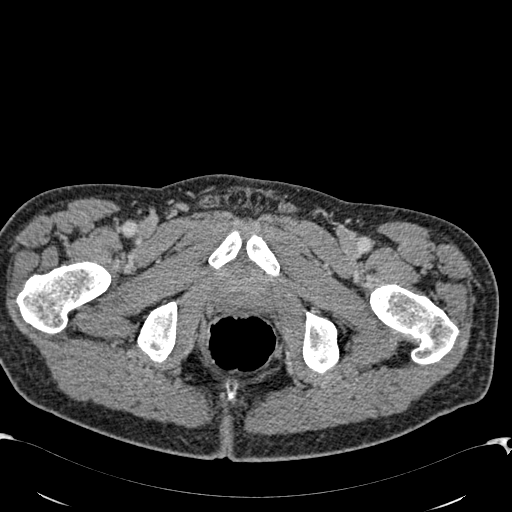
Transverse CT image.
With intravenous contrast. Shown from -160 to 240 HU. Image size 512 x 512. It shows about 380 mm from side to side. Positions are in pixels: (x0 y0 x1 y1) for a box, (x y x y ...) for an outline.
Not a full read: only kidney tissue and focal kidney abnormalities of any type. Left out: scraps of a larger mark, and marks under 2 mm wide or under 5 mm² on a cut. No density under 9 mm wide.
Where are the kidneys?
This slice is about 13 cm below the level of the kidneys and shows no kidney.
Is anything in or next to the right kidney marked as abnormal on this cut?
No.
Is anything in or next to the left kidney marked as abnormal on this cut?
No.